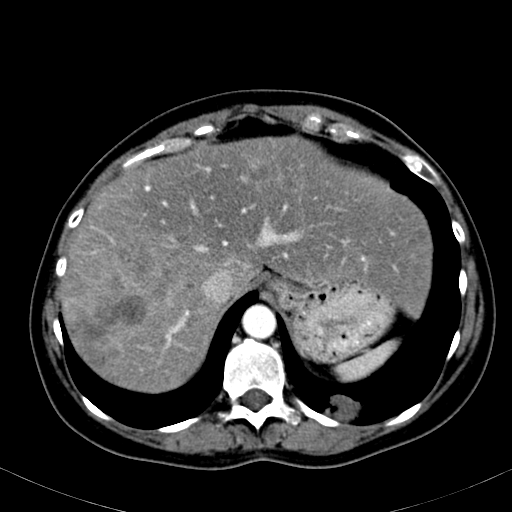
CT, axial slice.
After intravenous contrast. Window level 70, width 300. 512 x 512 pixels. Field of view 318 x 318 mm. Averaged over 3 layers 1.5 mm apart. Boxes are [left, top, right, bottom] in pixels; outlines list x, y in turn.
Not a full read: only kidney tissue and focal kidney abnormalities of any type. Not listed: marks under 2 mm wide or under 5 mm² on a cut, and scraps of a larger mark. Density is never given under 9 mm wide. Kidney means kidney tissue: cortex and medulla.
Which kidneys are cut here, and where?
No kidney is on this slice, which lies roughly 3 cm above the level of the kidneys.
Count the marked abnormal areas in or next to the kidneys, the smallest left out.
None.